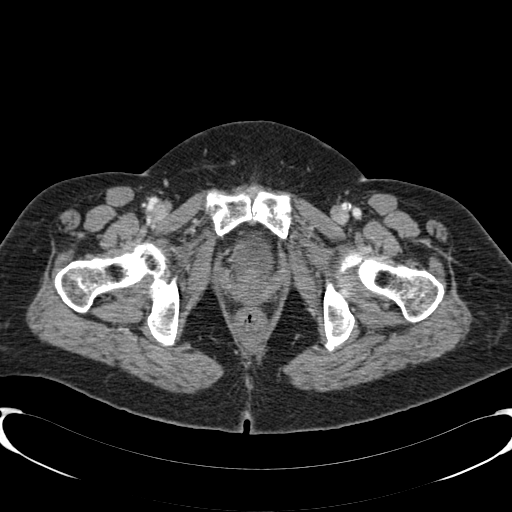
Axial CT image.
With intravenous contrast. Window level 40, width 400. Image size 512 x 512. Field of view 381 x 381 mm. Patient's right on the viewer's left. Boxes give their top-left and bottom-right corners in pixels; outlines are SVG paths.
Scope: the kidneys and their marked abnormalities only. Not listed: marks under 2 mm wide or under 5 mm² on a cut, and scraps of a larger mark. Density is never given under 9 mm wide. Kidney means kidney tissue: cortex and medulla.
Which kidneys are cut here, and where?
The slice lies below the level of the kidneys, by about 19 cm; no kidney tissue is cut.
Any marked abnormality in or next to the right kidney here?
No.
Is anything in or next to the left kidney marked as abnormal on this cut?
No.